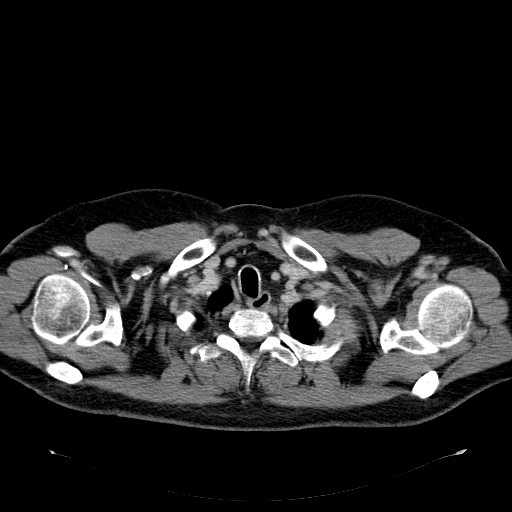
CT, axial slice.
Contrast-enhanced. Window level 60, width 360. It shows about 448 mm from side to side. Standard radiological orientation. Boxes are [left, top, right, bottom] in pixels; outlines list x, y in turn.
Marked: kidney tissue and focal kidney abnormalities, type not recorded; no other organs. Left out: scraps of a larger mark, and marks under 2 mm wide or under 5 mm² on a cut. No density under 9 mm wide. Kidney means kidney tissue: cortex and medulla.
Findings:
This slice is about 28 cm above the level of the kidneys and shows no kidney.